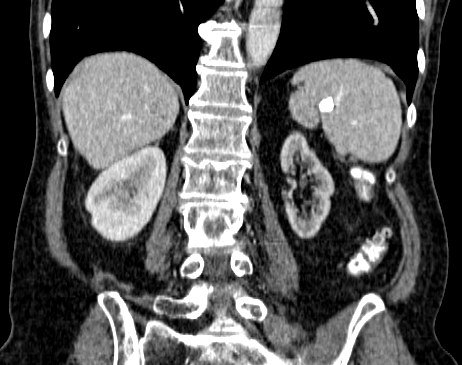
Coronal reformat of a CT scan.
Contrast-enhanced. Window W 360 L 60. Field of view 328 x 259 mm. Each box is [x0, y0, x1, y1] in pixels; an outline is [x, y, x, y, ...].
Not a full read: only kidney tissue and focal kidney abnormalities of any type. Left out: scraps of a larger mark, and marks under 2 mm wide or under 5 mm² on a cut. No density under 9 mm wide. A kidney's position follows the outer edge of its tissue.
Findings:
Right kidney tissue: [83, 144, 168, 240]. Left kidney [279, 129, 337, 240].
No focal abnormality is marked in either kidney on this image.